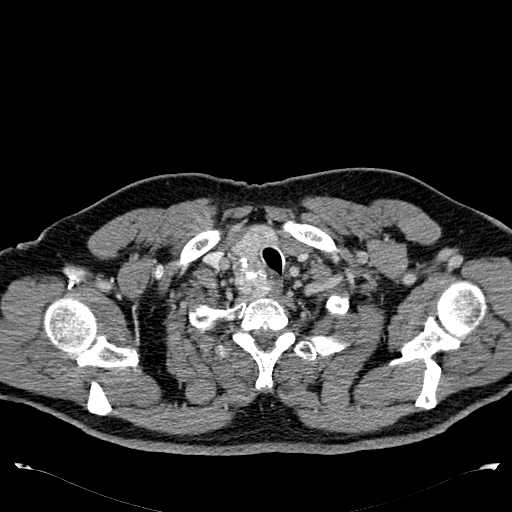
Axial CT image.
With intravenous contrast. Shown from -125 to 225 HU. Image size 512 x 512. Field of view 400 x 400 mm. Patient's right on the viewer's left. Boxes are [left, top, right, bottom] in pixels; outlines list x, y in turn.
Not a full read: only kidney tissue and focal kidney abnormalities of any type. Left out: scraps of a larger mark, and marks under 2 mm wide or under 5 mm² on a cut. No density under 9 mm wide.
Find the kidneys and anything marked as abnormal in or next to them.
The slice lies above the level of the kidneys, by roughly 27 cm; no kidney tissue is cut.